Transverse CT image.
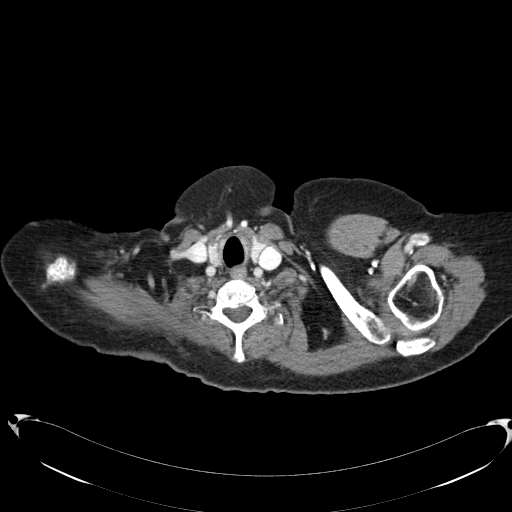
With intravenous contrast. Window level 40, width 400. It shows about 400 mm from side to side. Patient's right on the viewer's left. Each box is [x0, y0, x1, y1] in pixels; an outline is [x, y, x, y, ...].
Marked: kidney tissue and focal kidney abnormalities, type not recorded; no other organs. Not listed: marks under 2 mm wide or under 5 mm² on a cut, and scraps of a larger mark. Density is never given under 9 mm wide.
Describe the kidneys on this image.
The slice lies above the level of the kidneys, by roughly 27 cm; no kidney tissue is cut.